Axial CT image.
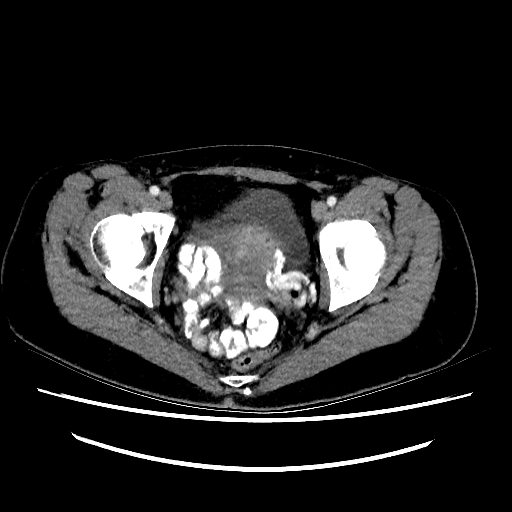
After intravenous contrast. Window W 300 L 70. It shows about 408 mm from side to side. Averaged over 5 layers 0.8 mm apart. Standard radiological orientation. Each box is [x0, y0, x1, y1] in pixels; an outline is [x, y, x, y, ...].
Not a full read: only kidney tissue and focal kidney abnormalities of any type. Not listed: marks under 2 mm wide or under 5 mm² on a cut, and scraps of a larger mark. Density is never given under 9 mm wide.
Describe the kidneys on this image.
No kidney is on this slice, which lies about 18 cm below the level of the kidneys.